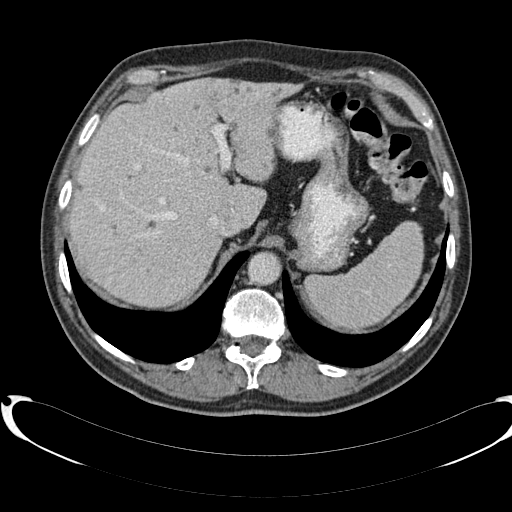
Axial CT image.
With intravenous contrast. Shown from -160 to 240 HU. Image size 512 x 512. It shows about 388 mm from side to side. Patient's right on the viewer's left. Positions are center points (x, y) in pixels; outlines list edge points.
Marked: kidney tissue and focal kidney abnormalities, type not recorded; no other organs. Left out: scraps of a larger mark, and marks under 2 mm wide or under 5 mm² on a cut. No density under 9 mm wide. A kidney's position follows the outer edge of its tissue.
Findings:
The slice lies above the level of the kidneys, by roughly 4 cm; no kidney tissue is cut.